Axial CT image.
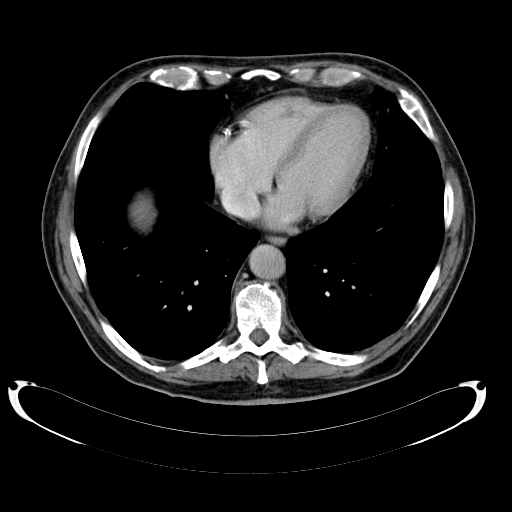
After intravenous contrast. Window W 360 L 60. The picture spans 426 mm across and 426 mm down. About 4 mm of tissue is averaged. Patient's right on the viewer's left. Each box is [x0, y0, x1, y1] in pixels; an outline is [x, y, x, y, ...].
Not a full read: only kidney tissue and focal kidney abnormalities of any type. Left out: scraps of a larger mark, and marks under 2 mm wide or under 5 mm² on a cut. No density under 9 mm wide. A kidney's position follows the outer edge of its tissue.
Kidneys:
No kidney is on this slice, which lies about 6 cm above the level of the kidneys.